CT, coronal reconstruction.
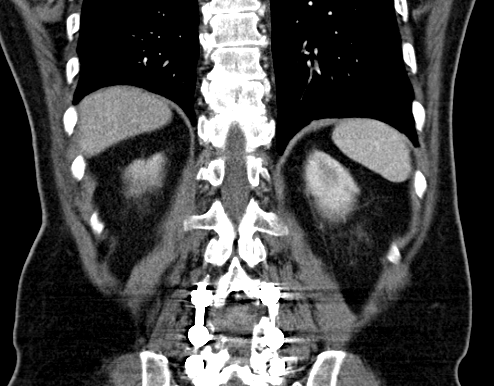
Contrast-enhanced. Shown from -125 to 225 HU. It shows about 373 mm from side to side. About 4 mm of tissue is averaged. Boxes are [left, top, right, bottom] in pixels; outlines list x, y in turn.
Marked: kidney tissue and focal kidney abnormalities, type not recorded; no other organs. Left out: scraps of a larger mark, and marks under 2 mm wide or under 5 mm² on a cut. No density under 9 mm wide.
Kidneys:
Right kidney tissue: outline [158, 154, 164, 154, 166, 156, 163, 164, 155, 168, 155, 170, 157, 172, 162, 173, 163, 175, 161, 181, 154, 182, 153, 184, 148, 184, 144, 186, 142, 188, 141, 193, 135, 194, 132, 193, 130, 186, 130, 179, 128, 176, 127, 169, 131, 167, 135, 161, 139, 161, 143, 166, 144, 166, 148, 159, 152, 156]. Left kidney tissue: outline [314, 151, 323, 152, 336, 160, 351, 176, 357, 187, 358, 193, 355, 198, 355, 203, 350, 207, 347, 213, 337, 215, 329, 215, 323, 213, 317, 204, 317, 201, 314, 196, 308, 191, 305, 176, 306, 165, 307, 160].
No lesion is recorded in the right kidney on this cut.